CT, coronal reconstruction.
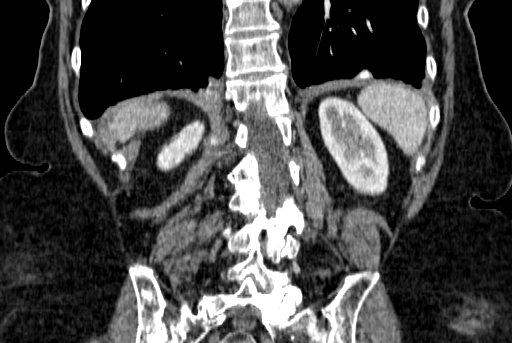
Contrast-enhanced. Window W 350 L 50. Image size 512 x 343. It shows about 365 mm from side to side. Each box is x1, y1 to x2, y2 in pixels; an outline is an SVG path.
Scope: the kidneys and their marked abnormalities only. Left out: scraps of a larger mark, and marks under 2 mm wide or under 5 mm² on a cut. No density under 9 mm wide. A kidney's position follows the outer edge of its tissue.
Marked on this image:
The right renal parenchyma is at x1=157 y1=120 x2=205 y2=172. Left kidney x1=317 y1=95 x2=391 y2=198.
Right renal focal lesion, at x1=180 y1=159 x2=188 y2=163; seen only at its margin on this cut.
No focal lesion is recorded in the left kidney on this cut.